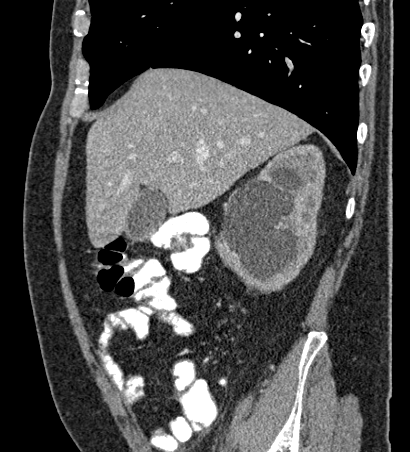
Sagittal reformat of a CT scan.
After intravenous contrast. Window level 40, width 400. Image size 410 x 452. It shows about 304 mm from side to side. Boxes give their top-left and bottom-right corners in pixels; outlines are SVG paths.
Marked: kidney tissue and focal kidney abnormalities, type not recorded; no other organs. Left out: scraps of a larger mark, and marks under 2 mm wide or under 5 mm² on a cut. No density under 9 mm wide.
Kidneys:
Right kidney x1=217 y1=142 x2=328 y2=295.
The right kidney shows no marked focal lesion here.